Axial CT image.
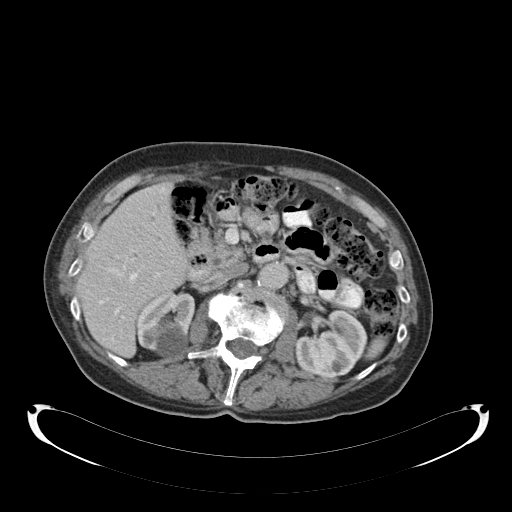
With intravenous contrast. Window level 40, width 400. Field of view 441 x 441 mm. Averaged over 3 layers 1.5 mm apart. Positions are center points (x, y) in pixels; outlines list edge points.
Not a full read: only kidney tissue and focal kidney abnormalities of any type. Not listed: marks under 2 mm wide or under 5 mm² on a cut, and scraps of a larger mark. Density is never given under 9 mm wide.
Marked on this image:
Right kidney tissue: outline (163, 292) (171, 292) (176, 296) (183, 294) (190, 295) (194, 300) (194, 315) (187, 335) (184, 335) (181, 329) (177, 326) (173, 328) (165, 328) (157, 340) (156, 350) (150, 350) (142, 346) (140, 343) (138, 335) (138, 319) (141, 311). Left kidney tissue: outline (336, 310) (344, 310) (351, 313) (359, 320) (367, 334) (365, 351) (363, 352) (361, 358) (356, 362) (354, 367) (345, 375) (338, 377) (325, 377) (310, 374) (298, 365) (296, 356) (297, 341) (302, 337) (317, 339) (320, 337) (320, 334) (325, 331) (329, 331) (331, 329) (329, 326) (330, 313), at the level of its interpolar region.
| Finding | Site and notes | Size | Density | Location |
|---|---|---|---|---|
| lesion, right kidney | - | 1.0 x 0.8 cm | - | center (148, 338) |
| lesion, right kidney | posterior part | 3.0 x 2.8 cm | attenuation near 10 HU, near water density, hypodense to the adjacent parenchyma (65 HU) | center (171, 342) |
| lesion, left kidney | posterior part | 1.0 x 0.8 cm | - | center (336, 367) |